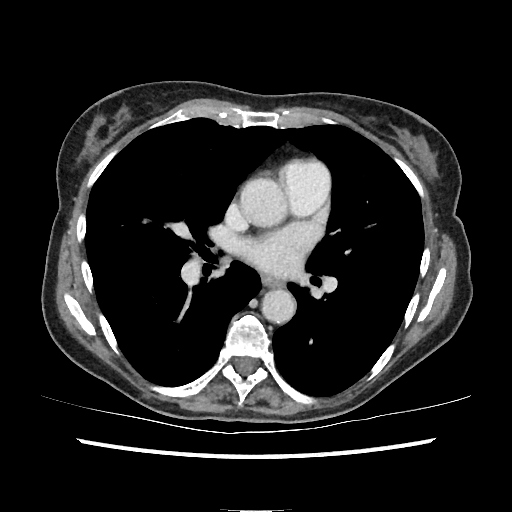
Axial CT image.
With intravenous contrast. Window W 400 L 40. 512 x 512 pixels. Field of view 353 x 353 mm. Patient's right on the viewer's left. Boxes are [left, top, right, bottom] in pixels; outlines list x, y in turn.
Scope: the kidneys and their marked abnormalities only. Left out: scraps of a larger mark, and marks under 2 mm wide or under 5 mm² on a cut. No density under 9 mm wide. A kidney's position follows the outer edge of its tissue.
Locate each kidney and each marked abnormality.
No kidney is on this slice, which lies about 13 cm above the level of the kidneys.